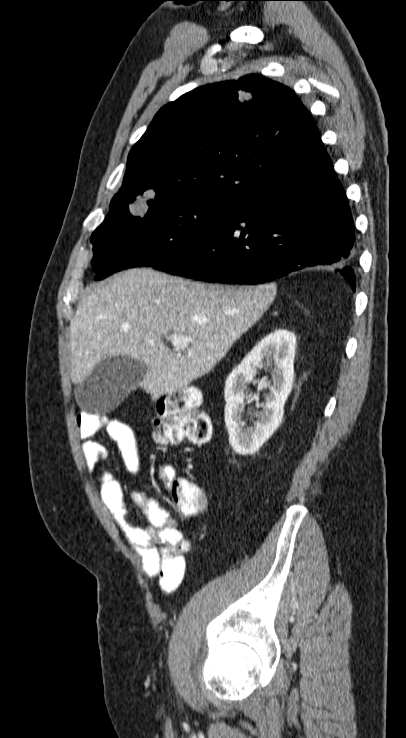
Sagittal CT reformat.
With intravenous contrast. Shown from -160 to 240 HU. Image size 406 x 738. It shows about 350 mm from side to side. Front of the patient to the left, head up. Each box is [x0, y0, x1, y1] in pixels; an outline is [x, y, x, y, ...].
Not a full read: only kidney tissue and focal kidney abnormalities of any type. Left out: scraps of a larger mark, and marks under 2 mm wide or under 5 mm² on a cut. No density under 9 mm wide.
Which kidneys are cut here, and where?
Right kidney tissue: [222, 327, 298, 458].
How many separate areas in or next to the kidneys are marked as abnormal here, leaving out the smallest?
None.
No focal abnormality is marked in the right kidney on this image.